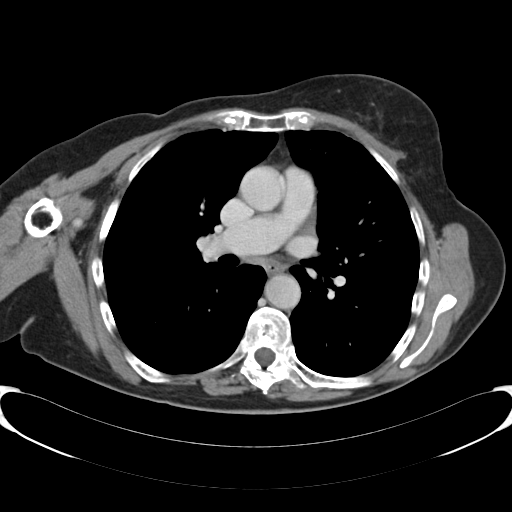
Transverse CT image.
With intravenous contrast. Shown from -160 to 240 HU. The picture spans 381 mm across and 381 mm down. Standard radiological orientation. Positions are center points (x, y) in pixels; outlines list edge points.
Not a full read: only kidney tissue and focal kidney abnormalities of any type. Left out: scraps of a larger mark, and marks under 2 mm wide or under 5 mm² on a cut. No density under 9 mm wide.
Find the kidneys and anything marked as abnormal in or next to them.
This slice is roughly 10 cm above the level of the kidneys and shows no kidney.